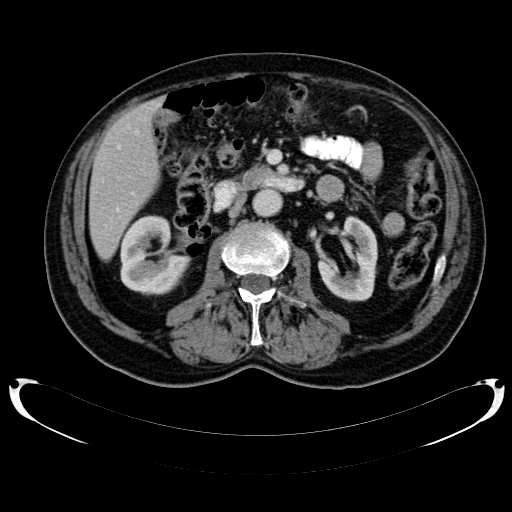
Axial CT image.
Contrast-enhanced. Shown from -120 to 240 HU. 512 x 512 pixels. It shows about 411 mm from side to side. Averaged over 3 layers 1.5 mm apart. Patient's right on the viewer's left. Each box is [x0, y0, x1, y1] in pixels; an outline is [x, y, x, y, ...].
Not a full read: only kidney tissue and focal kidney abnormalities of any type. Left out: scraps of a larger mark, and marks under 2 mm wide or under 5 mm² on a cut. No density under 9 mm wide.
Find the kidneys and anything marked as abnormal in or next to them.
The right renal parenchyma is at [119, 214, 190, 296]. Left kidney [316, 214, 380, 303]; the slice crosses its middle third.
No focal abnormality is recorded in either kidney on this cut.